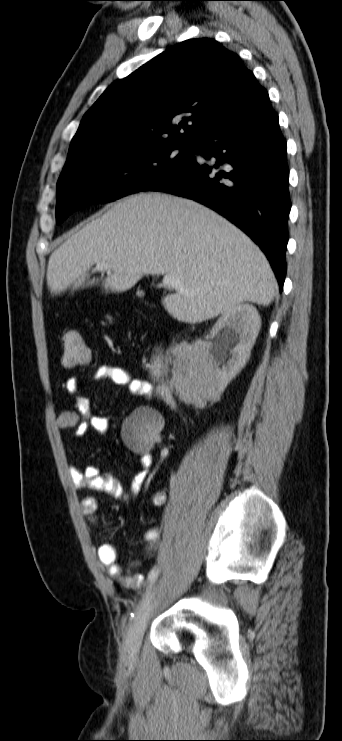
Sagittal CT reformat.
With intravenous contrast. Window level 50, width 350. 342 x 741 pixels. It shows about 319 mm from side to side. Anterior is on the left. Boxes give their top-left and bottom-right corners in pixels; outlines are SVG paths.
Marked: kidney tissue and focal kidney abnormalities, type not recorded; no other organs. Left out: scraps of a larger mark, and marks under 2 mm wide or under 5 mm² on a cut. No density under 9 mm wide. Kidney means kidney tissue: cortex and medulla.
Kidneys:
Right kidney tissue: outline M240 303H250L256 309L261 320V327L259 333L254 340L248 359L241 371L233 378L225 390L221 392L222 383L220 380V375L214 370L212 363L221 369H223L226 366L231 349L238 340V336L233 331L234 329L231 327H228L224 331L217 330L214 334L213 327L227 309Z.
| Finding and side | Description | Size on this cut | Attenuation | Position |
|---|---|---|---|---|
| focal abnormality, right kidney | anterior part | 64 by 51 mm | attenuation near 60 HU, close to the kidney tissue beside it (about 70 HU) | outline M189 343H207L212 365L214 369L220 374V379L222 382L221 394L216 401L194 408L183 404V401L185 400L183 399H179L182 398L184 397L180 396L178 394L180 391L171 384L175 372L171 366L177 365V364H174L180 361L176 359H173V356L170 350L173 348L174 345H184Z |